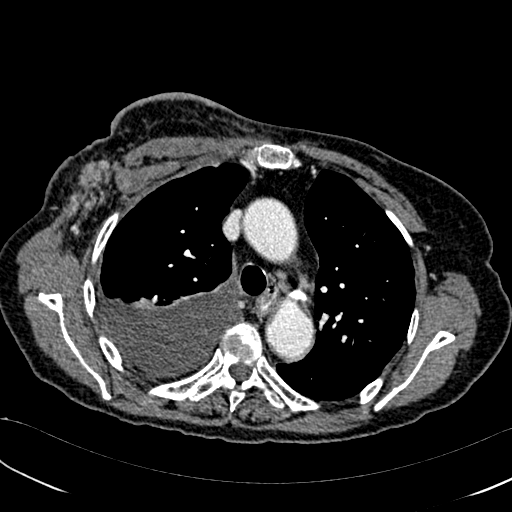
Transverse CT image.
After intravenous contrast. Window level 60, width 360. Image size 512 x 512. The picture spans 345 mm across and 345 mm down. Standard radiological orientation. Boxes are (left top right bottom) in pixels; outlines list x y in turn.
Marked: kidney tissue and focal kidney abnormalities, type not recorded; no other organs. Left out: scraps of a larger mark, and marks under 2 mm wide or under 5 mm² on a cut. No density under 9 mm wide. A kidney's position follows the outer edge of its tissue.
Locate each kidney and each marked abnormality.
The slice lies above the level of the kidney, by roughly 17 cm; no kidney tissue is cut.